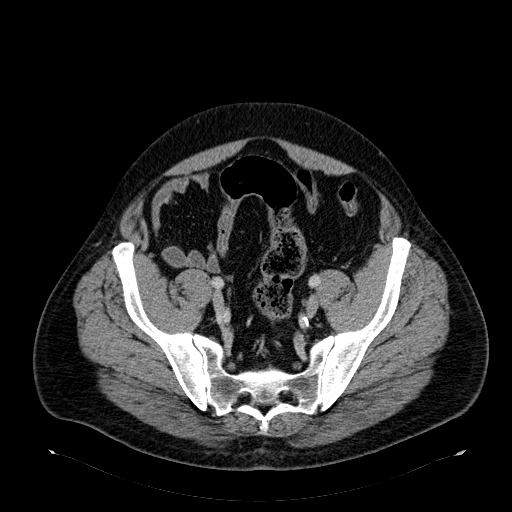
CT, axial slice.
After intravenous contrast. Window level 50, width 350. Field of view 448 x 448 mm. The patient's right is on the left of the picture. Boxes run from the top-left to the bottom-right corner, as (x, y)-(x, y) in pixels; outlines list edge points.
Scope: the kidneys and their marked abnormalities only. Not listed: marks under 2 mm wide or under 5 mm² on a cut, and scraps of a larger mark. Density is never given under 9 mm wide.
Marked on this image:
No kidney is on this slice, which lies roughly 12 cm below the level of the kidneys.